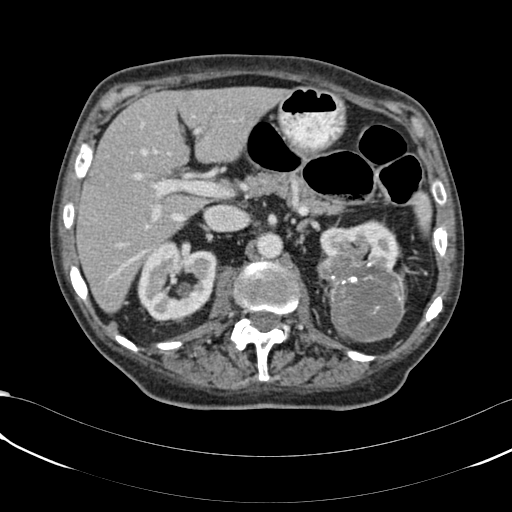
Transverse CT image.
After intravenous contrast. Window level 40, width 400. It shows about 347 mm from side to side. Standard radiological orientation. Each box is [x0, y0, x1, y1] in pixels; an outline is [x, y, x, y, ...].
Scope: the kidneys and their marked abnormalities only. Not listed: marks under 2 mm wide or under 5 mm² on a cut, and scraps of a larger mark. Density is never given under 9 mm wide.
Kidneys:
The right renal parenchyma is at [137, 240, 219, 322]. Left kidney tissue: outline [368, 222, 380, 223, 384, 225, 393, 234, 396, 240, 397, 254, 393, 261, 391, 272, 386, 269, 386, 262, 380, 259, 371, 259, 368, 261, 357, 262, 349, 257, 342, 255, 334, 255, 328, 258, 327, 257, 323, 247, 322, 238, 328, 231, 334, 229, 355, 229].
Focal lesion of the left kidney, 70 by 56 mm, outline [333, 255, 343, 255, 350, 257, 358, 262, 367, 261, 370, 259, 381, 259, 386, 261, 386, 268, 388, 270, 393, 273, 396, 272, 399, 275, 404, 290, 403, 314, 401, 323, 397, 327, 394, 334, 379, 341, 355, 341, 343, 335, 339, 331, 331, 318, 331, 306, 333, 300, 332, 282, 328, 278, 322, 276, 317, 269, 317, 265, 321, 260]; mean about 45 HU, hypodense to the adjacent parenchyma (100 HU), with spots above 300 HU.
No focal abnormality is marked in the right kidney on this image.